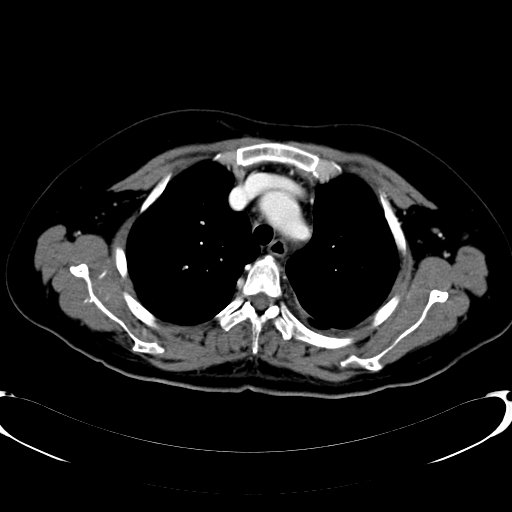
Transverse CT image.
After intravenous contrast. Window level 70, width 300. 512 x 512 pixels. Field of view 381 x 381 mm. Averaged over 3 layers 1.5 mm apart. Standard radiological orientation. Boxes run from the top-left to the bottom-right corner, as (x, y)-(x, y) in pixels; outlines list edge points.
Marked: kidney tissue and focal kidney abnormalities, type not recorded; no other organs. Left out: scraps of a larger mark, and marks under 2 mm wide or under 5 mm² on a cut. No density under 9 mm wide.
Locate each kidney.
No kidney is on this slice, which lies about 16 cm above the level of the kidneys.
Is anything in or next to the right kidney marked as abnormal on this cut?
No.
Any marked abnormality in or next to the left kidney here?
No.